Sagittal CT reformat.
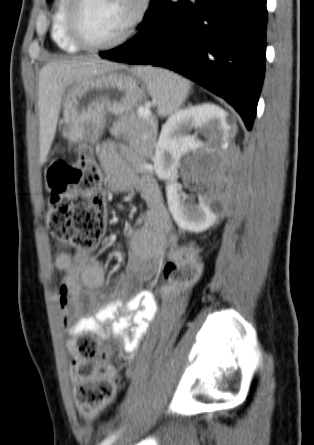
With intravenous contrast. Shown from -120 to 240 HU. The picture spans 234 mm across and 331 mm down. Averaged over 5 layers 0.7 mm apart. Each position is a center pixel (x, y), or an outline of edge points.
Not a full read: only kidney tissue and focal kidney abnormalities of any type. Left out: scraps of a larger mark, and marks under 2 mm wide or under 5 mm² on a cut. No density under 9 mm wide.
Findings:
Left kidney tissue: in two parts, outline (201, 104) (217, 105) (229, 113) (225, 121) (226, 123) (230, 125) (231, 129) (225, 139) (216, 139) (214, 141) (215, 143) (211, 144) (207, 149) (197, 151) (192, 155) (187, 155) (181, 160) (185, 161) (185, 164) (179, 169) (184, 175) (191, 176) (190, 180) (175, 178) (172, 181) (163, 181) (156, 174) (155, 164) (153, 161) (158, 148) (159, 137) (163, 126) (177, 112) (182, 111) (185, 108) and outline (204, 184) (208, 186) (206, 188) (208, 190) (206, 193) (207, 194) (212, 197) (212, 203) (210, 205) (211, 209) (218, 217) (222, 218) (218, 225) (204, 232) (194, 233) (187, 230) (180, 230) (177, 227) (170, 210) (166, 190) (167, 186) (177, 186) (178, 191) (183, 194) (182, 196) (186, 203) (196, 204) (199, 202) (198, 194) (204, 187).
[{"finding": "focal abnormality", "kidney": "left", "site": "posterior part", "size": "78 x 47 mm", "density": "about 60 HU inside, lower than the kidney tissue beside it (about 115 HU)", "location": "outline (232, 114) (236, 116) (238, 125) (238, 130) (235, 134) (236, 138) (234, 143) (240, 149) (241, 163) (243, 166) (242, 169) (236, 171) (239, 181) (237, 186) (237, 199) (229, 205) (232, 210) (228, 212) (225, 217) (220, 218) (217, 217) (210, 208) (212, 199) (210, 196) (206, 194) (208, 191) (206, 188) (208, 187) (203, 183) (193, 181) (191, 177) (188, 175) (182, 175) (179, 168) (185, 163) (183, 161) (181, 161) (186, 155) (191, 155) (196, 151) (200, 151) (203, 148) (207, 148) (211, 143) (215, 142) (214, 139) (224, 139) (226, 137) (231, 128) (226, 124) (225, 118) (227, 115)"}]